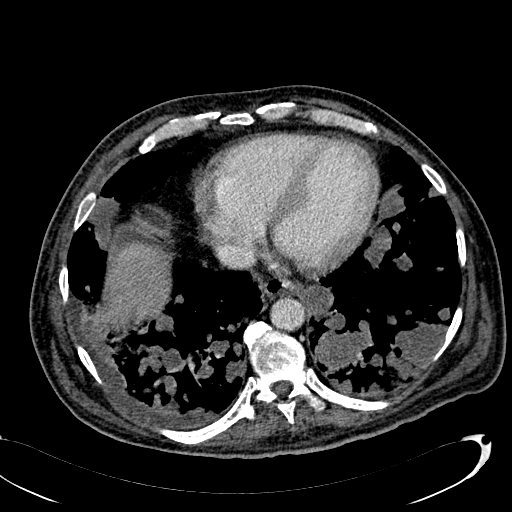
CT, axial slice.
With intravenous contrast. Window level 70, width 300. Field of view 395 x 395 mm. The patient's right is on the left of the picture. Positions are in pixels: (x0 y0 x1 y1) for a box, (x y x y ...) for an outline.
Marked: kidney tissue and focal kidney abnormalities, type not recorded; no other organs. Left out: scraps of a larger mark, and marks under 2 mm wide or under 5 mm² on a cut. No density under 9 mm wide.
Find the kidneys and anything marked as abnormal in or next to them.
This slice is about 6 cm above the level of the kidneys and shows no kidney.